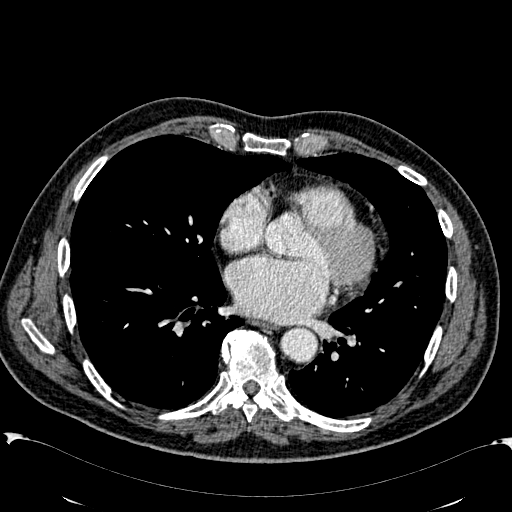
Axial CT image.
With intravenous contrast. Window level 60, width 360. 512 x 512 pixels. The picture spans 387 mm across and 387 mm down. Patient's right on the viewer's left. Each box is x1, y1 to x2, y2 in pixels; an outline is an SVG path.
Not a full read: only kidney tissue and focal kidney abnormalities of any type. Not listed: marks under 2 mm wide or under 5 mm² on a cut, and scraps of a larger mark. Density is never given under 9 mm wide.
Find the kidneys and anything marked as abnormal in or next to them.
This slice is roughly 10 cm above the level of the kidneys and shows no kidney.